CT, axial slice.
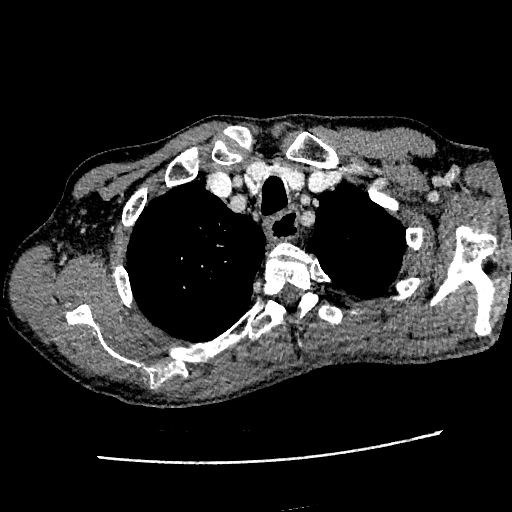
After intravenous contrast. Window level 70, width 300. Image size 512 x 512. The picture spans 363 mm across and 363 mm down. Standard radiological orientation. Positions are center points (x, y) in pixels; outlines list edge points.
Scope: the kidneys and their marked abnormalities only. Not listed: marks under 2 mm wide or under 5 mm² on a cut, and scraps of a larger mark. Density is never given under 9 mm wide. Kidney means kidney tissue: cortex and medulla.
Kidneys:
No kidney is on this slice, which lies about 19 cm above the level of the kidneys.